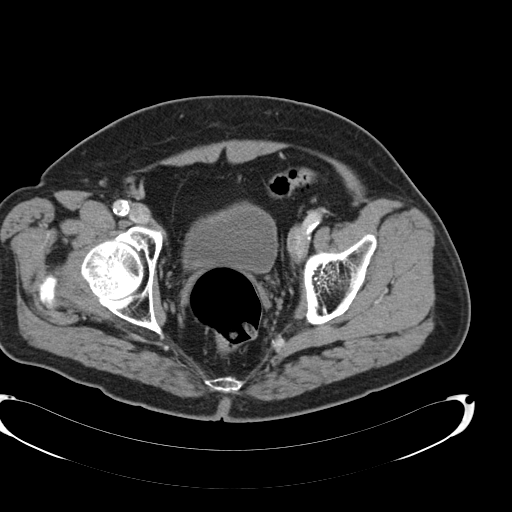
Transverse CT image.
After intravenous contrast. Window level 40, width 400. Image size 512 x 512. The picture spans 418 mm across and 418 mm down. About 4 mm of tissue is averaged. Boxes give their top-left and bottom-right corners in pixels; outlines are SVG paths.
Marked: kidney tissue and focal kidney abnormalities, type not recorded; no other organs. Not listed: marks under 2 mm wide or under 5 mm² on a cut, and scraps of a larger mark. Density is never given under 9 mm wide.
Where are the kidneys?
The slice lies below the level of the kidneys, by about 13 cm; no kidney tissue is cut.
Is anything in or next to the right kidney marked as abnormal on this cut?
No.
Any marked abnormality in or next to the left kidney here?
No.